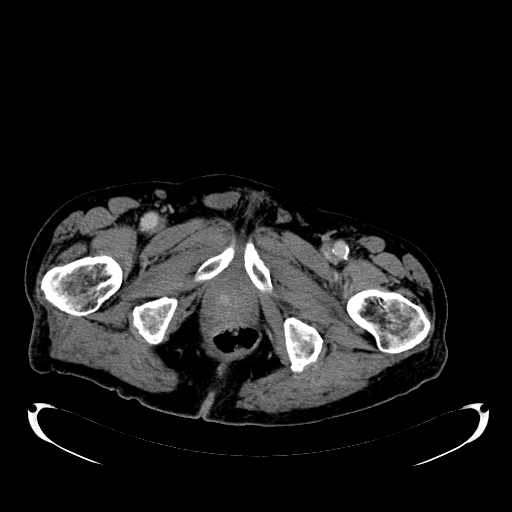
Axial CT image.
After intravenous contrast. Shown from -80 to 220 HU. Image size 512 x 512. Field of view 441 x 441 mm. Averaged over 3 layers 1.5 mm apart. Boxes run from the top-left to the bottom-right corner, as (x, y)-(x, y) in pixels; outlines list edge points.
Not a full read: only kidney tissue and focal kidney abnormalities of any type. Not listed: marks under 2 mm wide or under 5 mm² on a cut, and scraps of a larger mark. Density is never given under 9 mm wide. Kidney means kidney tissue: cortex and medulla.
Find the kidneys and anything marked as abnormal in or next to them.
No kidney is on this slice, which lies roughly 17 cm below the level of the kidneys.